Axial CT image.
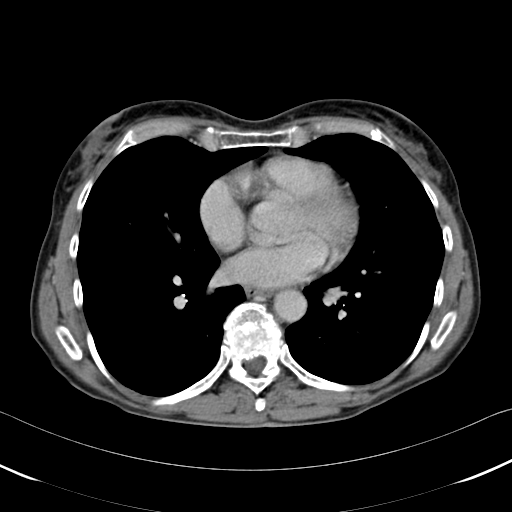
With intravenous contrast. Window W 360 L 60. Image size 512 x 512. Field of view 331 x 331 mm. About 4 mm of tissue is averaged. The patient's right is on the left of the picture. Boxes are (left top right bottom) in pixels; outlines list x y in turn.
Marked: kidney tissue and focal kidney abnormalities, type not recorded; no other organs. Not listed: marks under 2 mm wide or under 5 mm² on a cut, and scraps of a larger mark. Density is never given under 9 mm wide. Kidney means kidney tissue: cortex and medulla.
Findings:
No kidney is on this slice, which lies about 10 cm above the level of the kidneys.